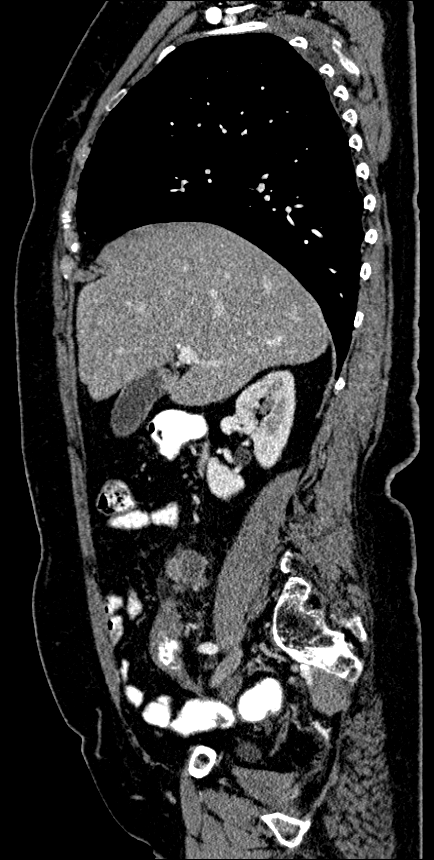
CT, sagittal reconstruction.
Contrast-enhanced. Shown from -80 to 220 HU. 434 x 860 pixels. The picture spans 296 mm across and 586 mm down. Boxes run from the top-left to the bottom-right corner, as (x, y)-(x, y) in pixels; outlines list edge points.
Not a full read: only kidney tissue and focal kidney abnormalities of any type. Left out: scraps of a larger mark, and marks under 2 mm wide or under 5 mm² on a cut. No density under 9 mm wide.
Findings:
Right kidney tissue: in two parts, outline (212, 460) (216, 460) (230, 470) (235, 470) (242, 480) (242, 485) (239, 489) (229, 497) (216, 496) (210, 487) (210, 482) (208, 480) (208, 469) (210, 467) (210, 462) and outline (273, 370) (287, 370) (292, 376) (293, 385) (295, 388) (295, 410) (293, 412) (292, 425) (290, 427) (289, 435) (278, 459) (271, 465) (264, 466) (257, 459) (254, 450) (254, 443) (243, 431) (243, 425) (236, 413) (236, 402) (239, 396) (246, 389) (261, 380).
The right kidney shows no marked focal lesion here.